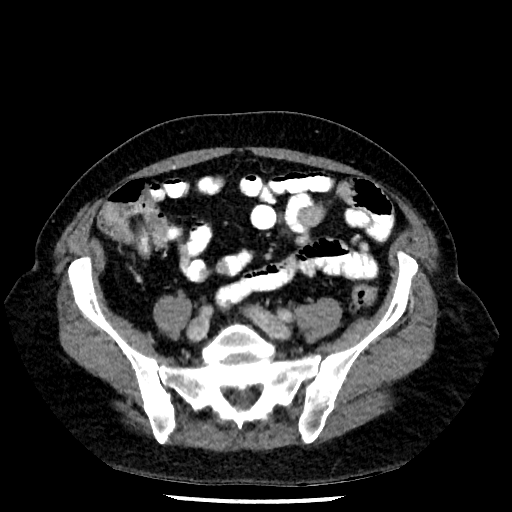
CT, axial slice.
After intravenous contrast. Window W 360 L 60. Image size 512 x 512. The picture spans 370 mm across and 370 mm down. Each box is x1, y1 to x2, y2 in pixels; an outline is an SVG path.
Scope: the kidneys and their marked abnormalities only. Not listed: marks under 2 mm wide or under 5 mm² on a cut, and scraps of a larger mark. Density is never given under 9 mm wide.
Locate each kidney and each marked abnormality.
This slice is roughly 4 cm below the level of the kidneys and shows no kidney.